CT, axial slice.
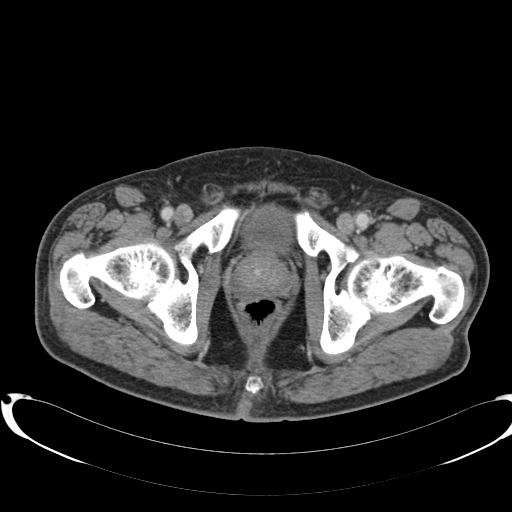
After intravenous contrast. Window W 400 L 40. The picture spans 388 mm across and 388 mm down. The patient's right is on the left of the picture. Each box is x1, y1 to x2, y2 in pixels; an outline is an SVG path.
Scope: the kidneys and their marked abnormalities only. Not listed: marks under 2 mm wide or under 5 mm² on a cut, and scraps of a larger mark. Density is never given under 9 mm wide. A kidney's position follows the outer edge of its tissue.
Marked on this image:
This slice is about 17 cm below the level of the kidneys and shows no kidney.